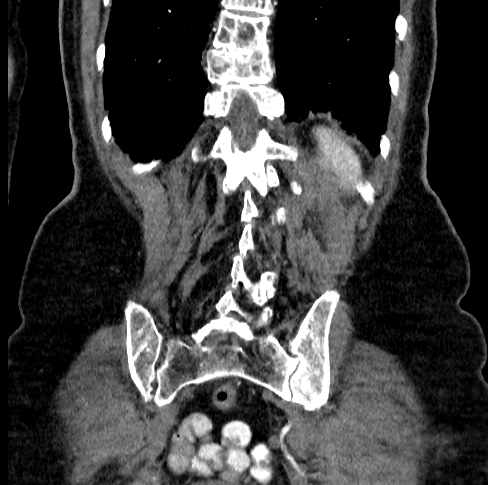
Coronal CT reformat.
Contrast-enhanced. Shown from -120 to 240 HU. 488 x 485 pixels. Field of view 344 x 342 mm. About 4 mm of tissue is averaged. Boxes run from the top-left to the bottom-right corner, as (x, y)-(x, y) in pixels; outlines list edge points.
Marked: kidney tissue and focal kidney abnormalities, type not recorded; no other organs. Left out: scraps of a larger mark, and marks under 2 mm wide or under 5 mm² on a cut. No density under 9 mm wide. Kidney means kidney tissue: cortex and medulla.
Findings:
The right kidney is not seen on this cut. Left kidney tissue: (316, 128)-(365, 191).
No focal abnormality is recorded in the left kidney on this cut.